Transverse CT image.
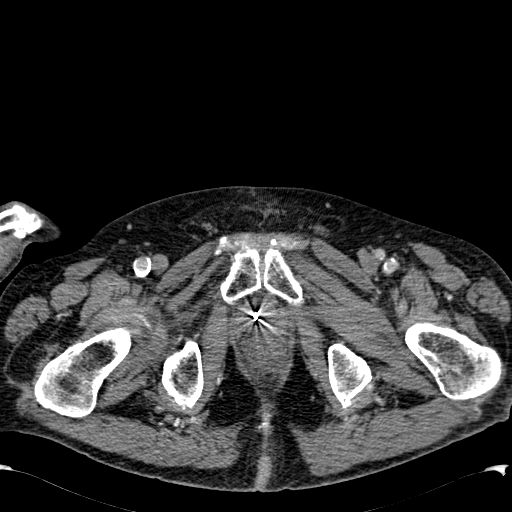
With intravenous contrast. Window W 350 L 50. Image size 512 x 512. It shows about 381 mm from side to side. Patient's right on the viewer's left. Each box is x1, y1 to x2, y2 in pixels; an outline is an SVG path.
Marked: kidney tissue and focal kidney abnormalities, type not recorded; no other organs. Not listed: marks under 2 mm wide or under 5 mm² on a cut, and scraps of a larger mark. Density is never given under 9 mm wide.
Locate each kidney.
The slice lies below the level of the kidneys, by roughly 22 cm; no kidney tissue is cut.
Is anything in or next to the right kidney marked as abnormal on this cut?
No.
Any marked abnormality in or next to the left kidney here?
No.